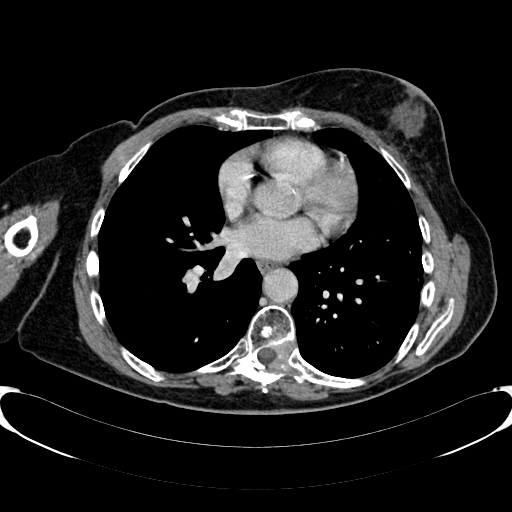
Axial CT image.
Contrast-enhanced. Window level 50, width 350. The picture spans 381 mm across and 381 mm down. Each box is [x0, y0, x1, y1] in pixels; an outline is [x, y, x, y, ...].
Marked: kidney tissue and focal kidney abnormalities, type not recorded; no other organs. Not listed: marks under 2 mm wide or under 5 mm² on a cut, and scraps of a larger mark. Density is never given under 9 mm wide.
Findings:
This slice is about 7 cm above the level of the kidneys and shows no kidney.